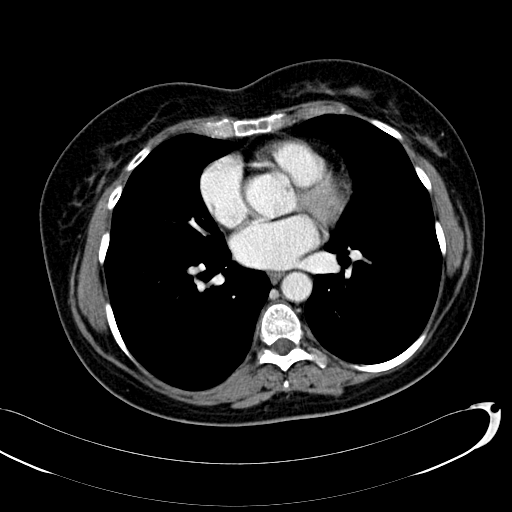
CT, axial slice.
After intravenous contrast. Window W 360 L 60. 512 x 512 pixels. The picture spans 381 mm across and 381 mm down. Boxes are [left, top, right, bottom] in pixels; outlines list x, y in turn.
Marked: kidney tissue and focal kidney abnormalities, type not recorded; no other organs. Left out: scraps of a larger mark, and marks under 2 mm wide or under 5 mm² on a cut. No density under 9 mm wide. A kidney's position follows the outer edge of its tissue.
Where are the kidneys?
No kidney is on this slice, which lies about 12 cm above the level of the kidneys.
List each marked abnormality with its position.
None.